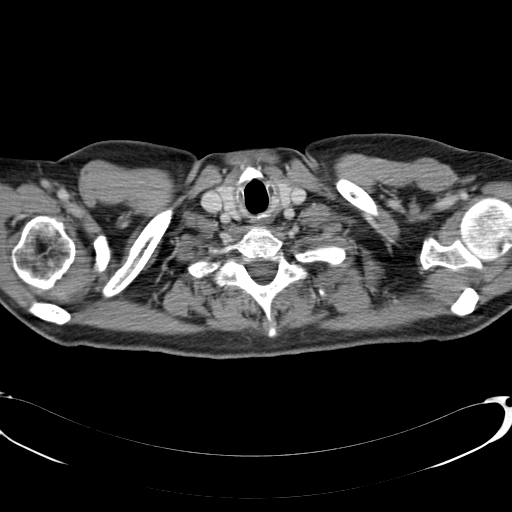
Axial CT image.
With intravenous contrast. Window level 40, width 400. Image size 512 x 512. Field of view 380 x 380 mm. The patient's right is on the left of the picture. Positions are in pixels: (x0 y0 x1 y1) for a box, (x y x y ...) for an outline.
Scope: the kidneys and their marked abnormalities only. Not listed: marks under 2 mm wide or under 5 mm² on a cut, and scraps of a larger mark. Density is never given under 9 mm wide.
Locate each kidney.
This slice is about 25 cm above the level of the kidneys and shows no kidney.
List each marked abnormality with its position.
None.